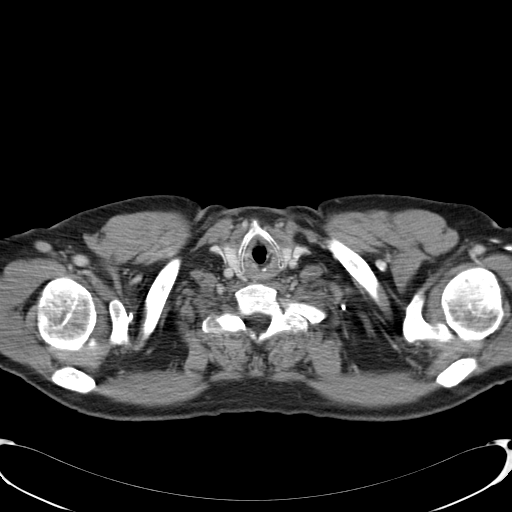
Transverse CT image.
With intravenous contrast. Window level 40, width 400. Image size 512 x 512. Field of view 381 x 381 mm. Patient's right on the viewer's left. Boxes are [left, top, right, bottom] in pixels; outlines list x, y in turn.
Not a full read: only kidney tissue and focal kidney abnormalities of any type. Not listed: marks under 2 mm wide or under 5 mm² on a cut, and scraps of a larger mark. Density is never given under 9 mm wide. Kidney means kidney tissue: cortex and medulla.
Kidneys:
This slice is roughly 30 cm above the level of the kidneys and shows no kidney.